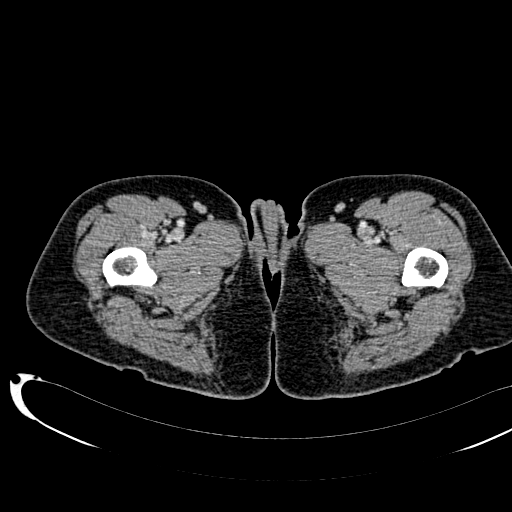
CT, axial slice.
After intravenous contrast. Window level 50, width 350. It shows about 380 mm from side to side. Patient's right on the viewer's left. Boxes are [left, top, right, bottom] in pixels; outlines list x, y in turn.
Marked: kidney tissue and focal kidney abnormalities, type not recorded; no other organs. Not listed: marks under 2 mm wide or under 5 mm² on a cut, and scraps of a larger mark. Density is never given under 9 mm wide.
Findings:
This slice is roughly 24 cm below the level of the kidneys and shows no kidney.